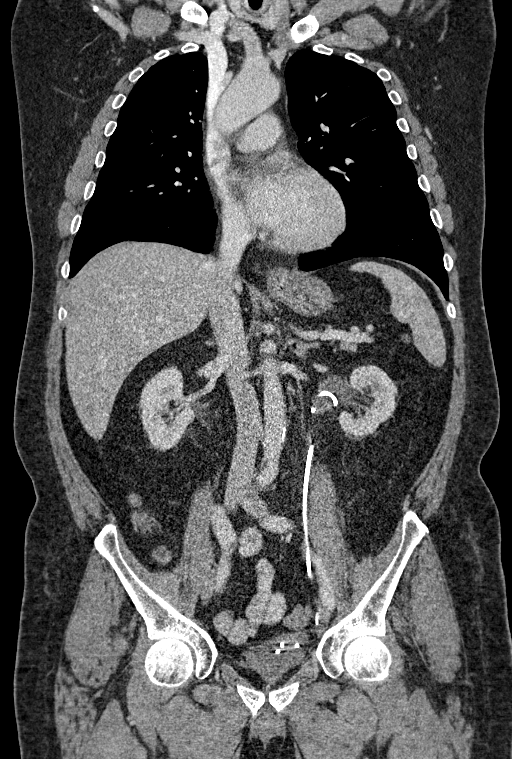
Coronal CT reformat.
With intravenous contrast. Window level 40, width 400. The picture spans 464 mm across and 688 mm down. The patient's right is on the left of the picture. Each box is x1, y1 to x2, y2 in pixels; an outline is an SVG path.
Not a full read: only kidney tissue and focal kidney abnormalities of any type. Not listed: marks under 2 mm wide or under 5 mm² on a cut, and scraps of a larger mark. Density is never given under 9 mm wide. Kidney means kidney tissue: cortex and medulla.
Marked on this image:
Right kidney tissue: x1=139 y1=366 x2=197 y2=452. Left kidney tissue: x1=337 y1=363 x2=400 y2=438.
No focal abnormality is marked in either kidney on this image.